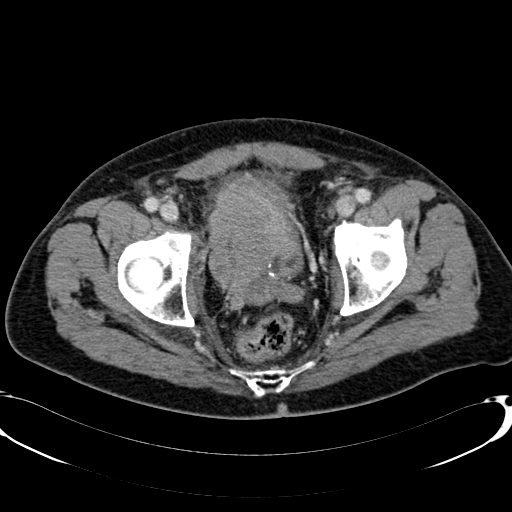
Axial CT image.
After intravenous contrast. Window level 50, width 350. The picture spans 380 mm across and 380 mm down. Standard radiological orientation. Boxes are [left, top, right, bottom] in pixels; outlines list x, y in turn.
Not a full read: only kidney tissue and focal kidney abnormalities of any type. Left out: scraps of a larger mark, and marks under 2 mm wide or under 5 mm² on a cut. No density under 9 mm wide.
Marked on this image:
No kidney is on this slice, which lies about 15 cm below the level of the kidneys.